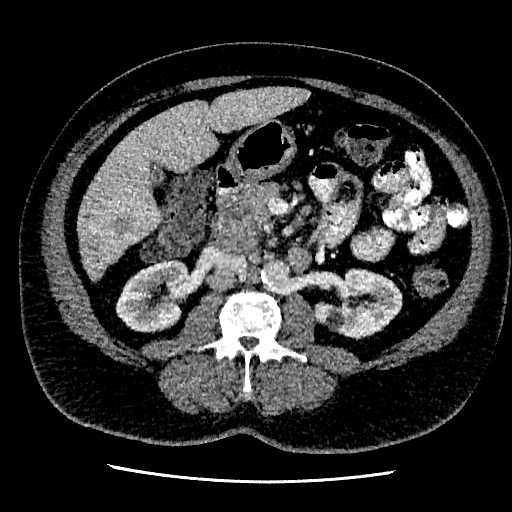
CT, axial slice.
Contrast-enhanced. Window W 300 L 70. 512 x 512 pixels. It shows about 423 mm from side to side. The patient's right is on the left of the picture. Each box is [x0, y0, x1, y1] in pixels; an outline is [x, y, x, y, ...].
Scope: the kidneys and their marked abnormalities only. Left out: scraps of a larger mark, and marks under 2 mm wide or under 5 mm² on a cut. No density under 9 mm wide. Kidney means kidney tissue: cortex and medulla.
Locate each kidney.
Right kidney tissue: outline [164, 261, 178, 261, 184, 263, 183, 265, 187, 270, 186, 281, 176, 287, 168, 287, 165, 283, 159, 284, 157, 287, 151, 290, 150, 296, 147, 299, 147, 302, 151, 306, 156, 306, 159, 302, 164, 300, 175, 302, 181, 308, 181, 317, 178, 321, 167, 329, 161, 331, 153, 331, 153, 333, 142, 333, 138, 330, 133, 329, 119, 318, 116, 312, 116, 303, 118, 302, 118, 299, 125, 285, 133, 276, 140, 271, 155, 265, 156, 263, 161, 263], at the level of its interpolar region. Left kidney tissue: outline [352, 269, 366, 270, 373, 272, 374, 274, 386, 277, 388, 280, 396, 284, 397, 287, 401, 290, 403, 297, 402, 309, 398, 315, 393, 319, 389, 326, 372, 336, 368, 336, 367, 338, 361, 339, 350, 338, 349, 336, 335, 332, 339, 326, 344, 323, 343, 318, 340, 313, 334, 310, 332, 311, 330, 313, 330, 316, 326, 319, 327, 327, 319, 324, 315, 314, 315, 308, 318, 304, 353, 307, 354, 309, 355, 309, 358, 306, 367, 306, 369, 304, 375, 303, 376, 300, 372, 295, 359, 295, 349, 290, 345, 277, 347, 272]; the slice crosses its interpolar region.
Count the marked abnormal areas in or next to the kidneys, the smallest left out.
One.
The left kidney has an abnormality of 17 by 15 mm, medial part, at [325, 309, 345, 332]; average density 0 HU, hypodense to the adjacent parenchyma (120 HU).
No focal abnormality is marked in the right kidney on this image.